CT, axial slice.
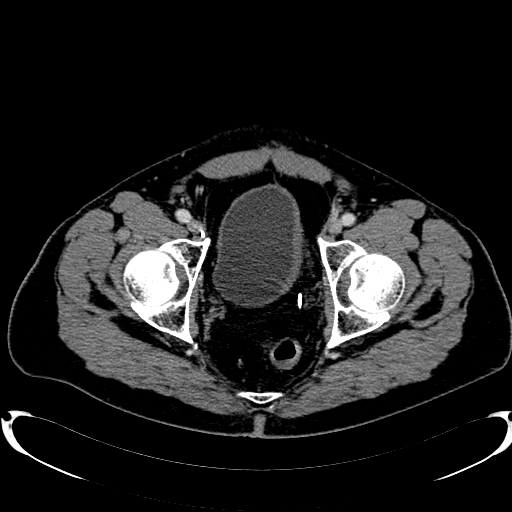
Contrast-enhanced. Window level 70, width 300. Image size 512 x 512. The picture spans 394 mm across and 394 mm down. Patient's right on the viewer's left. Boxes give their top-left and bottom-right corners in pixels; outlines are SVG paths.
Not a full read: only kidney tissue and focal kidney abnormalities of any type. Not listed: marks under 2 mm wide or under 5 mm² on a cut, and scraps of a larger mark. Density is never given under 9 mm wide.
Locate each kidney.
The slice lies below the level of the kidneys, by roughly 16 cm; no kidney tissue is cut.
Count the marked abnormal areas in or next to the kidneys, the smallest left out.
None.